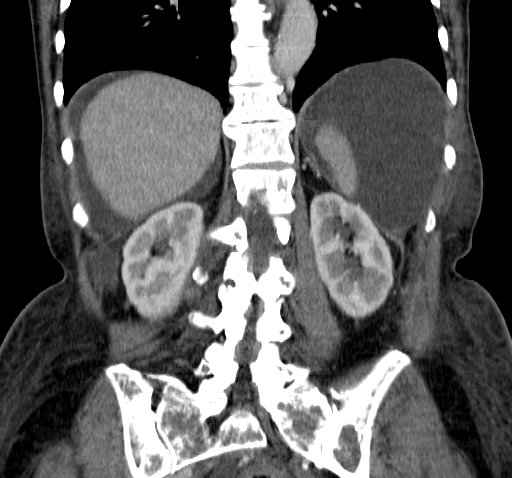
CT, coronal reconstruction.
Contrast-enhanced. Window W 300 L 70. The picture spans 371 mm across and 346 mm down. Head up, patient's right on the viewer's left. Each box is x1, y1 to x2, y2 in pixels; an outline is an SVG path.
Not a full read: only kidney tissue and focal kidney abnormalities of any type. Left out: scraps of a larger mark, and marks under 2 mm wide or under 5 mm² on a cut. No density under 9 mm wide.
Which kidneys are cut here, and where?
Right kidney tissue: outline M180 199H192L203 208V221L198 237V255L195 264L189 272L184 290L180 295L178 303L174 309L170 313L163 315L159 319H149L140 314L128 299L127 289L122 277L124 248L133 232L141 224L144 223L151 215L164 207L176 203Z. Left kidney tissue: outline M324 193H333L340 195L350 201L361 205L389 250L393 267V284L388 291L384 303L377 310L366 315L353 316L341 310L335 304L319 277L311 232V206L316 197Z.
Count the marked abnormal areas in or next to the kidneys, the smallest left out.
None.
No focal abnormality is marked in either kidney on this image.